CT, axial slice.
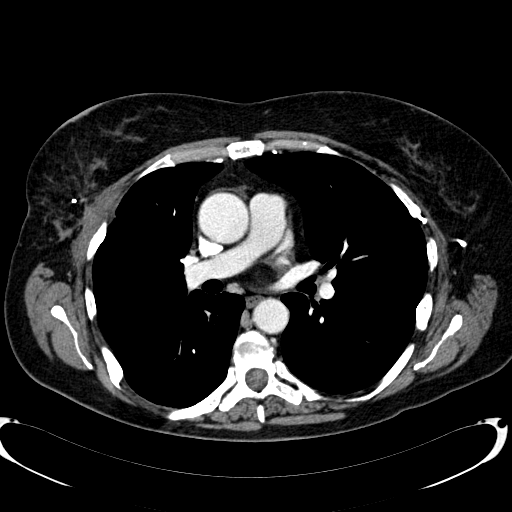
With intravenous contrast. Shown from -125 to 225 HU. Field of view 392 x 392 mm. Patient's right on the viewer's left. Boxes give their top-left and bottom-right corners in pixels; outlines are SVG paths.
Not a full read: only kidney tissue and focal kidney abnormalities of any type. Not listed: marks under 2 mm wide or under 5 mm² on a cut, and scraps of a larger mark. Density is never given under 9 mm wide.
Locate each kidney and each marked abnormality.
No kidney is on this slice, which lies about 16 cm above the level of the kidneys.